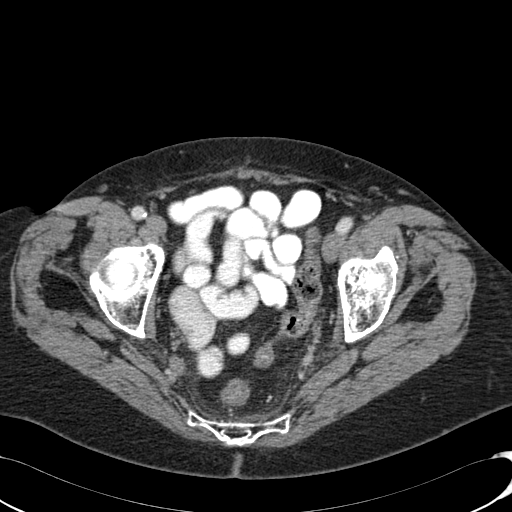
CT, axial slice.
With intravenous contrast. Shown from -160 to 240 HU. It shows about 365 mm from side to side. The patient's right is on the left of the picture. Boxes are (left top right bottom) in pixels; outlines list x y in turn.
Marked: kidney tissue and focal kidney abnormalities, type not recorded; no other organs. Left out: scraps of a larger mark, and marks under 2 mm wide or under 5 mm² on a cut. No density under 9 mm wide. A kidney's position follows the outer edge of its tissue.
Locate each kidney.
The slice lies below the level of the kidneys, by roughly 12 cm; no kidney tissue is cut.
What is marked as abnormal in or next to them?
None.